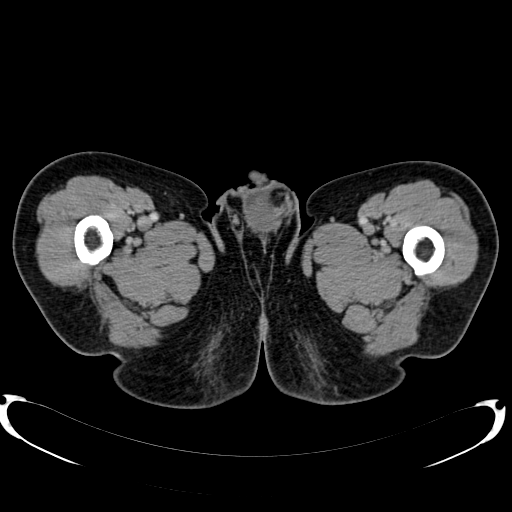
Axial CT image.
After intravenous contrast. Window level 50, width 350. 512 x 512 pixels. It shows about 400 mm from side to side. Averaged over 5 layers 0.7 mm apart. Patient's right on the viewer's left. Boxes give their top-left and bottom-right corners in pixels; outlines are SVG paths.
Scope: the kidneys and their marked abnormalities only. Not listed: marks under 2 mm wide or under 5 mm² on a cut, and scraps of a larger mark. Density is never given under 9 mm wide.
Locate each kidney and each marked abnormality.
The slice lies below the level of the kidneys, by about 27 cm; no kidney tissue is cut.